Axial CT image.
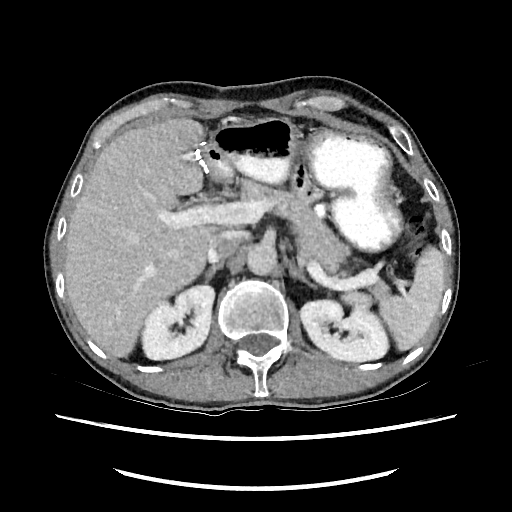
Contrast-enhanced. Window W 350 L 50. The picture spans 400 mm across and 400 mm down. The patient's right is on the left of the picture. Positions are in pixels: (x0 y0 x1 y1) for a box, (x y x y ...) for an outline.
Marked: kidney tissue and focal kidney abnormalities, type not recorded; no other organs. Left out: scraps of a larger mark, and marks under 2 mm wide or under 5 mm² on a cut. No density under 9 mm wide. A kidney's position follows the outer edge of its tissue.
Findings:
Right kidney tissue: (140 284 217 363). Left kidney tissue: (299 299 389 363).
No lesion is recorded in either kidney on this cut.